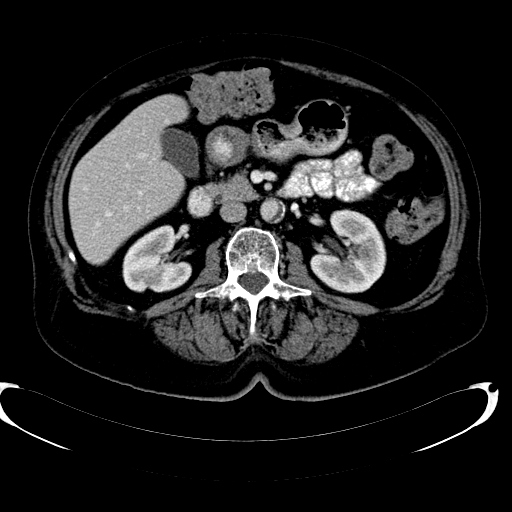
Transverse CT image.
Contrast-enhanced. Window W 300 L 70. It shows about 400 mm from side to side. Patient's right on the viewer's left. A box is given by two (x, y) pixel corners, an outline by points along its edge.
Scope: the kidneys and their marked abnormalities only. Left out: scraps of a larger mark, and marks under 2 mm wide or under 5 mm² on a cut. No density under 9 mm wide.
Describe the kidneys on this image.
Right kidney tissue: outline (165, 225) (173, 228) (175, 243) (172, 250) (160, 258) (160, 261) (164, 262) (165, 264) (177, 264) (178, 262) (187, 262) (191, 266) (191, 275) (189, 276) (186, 283) (184, 283) (178, 288) (170, 289) (169, 291) (159, 293) (155, 292) (153, 289) (150, 288) (147, 288) (143, 292) (133, 291) (128, 287) (124, 280) (124, 257) (127, 254) (129, 248) (138, 239) (144, 236) (145, 234) (151, 232) (152, 230) (164, 227), cut through its interpolar region. Left kidney tissue: outline (340, 210) (356, 211) (367, 216) (375, 224) (376, 228) (379, 230) (381, 237) (383, 238) (385, 252) (387, 253) (387, 261) (385, 262) (383, 274) (369, 289) (367, 289) (364, 292) (337, 291) (336, 289) (329, 287) (327, 284) (325, 284) (312, 271) (311, 268) (312, 257) (315, 255) (319, 255) (321, 253) (322, 255) (331, 255) (338, 257) (341, 261) (345, 261) (349, 258) (349, 256) (351, 257) (356, 253) (356, 248) (351, 241) (346, 237) (338, 235) (335, 232) (332, 224) (330, 223) (330, 216) (333, 212), cut through its interpolar region.
No focal abnormality is recorded in the right kidney on this cut.